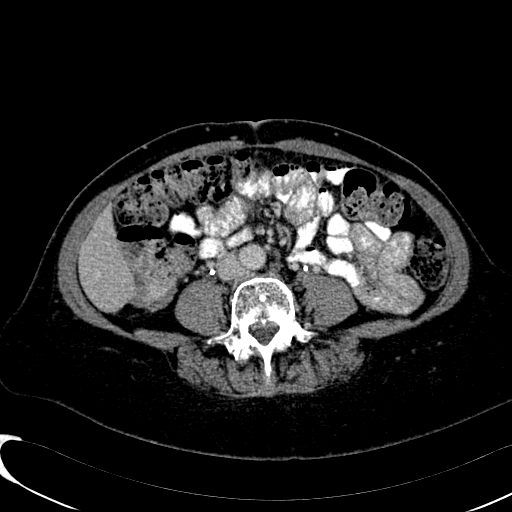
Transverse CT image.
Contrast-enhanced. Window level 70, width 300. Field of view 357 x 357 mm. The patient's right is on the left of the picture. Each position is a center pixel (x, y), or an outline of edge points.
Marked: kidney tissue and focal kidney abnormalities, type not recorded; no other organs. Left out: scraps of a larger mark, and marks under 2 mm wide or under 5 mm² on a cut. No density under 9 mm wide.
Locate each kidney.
The slice lies below the level of the kidneys, by less than 3 cm; no kidney tissue is cut.
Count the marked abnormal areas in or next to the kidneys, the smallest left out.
None.